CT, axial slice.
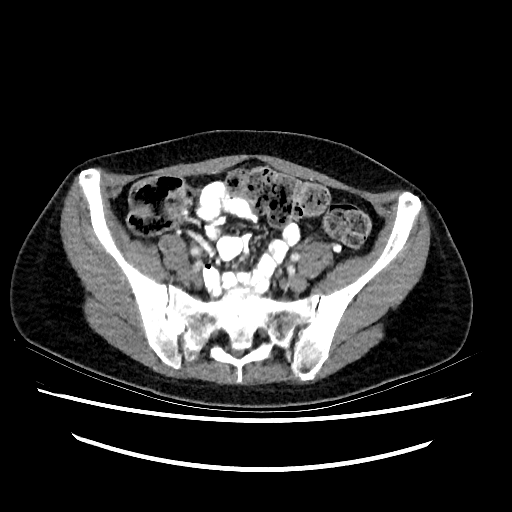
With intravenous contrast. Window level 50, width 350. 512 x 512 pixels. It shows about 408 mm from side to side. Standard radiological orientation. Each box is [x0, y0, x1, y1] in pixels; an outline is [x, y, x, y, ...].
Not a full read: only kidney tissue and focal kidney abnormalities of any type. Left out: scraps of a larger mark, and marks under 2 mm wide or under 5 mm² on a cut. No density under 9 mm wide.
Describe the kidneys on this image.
No kidney is on this slice, which lies about 9 cm below the level of the kidneys.